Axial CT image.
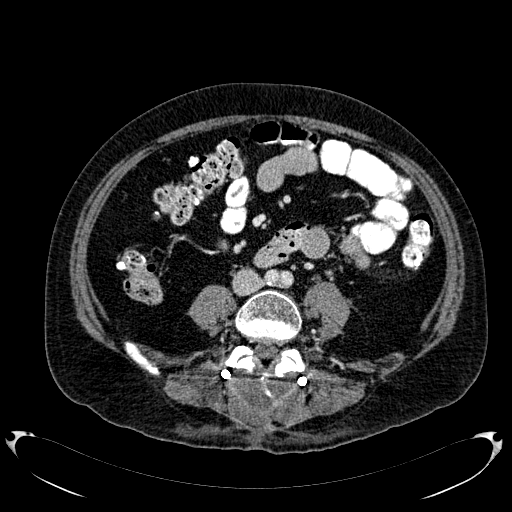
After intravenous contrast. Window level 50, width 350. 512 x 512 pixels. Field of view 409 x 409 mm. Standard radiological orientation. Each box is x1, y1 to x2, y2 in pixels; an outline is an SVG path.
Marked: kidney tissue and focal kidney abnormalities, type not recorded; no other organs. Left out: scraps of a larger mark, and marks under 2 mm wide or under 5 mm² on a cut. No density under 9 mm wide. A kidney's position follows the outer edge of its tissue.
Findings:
No kidney is on this slice, which lies roughly 3 cm below the level of the kidneys.